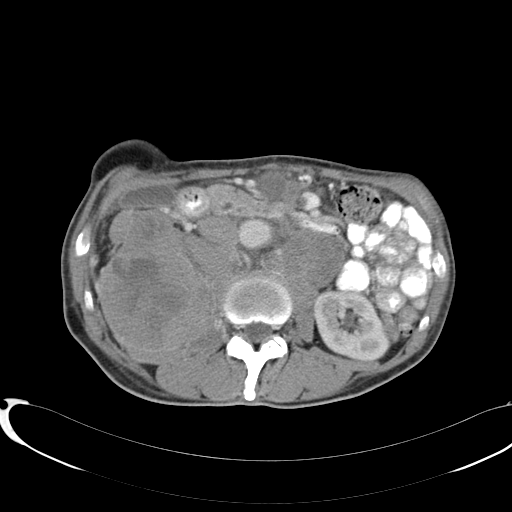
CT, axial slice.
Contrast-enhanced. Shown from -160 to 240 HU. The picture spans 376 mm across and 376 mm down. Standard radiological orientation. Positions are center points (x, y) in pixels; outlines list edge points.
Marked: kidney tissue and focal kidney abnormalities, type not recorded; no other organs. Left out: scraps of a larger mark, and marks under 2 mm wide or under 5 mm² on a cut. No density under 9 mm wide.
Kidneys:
No right kidney on this image. Left kidney tissue: outline (326, 292) (338, 292) (343, 294) (359, 295) (370, 302) (380, 317) (387, 338) (389, 340) (389, 347) (383, 356) (376, 360) (357, 360) (342, 356) (331, 350) (325, 344) (316, 323) (315, 302) (321, 294).
The left kidney shows no marked focal lesion here.